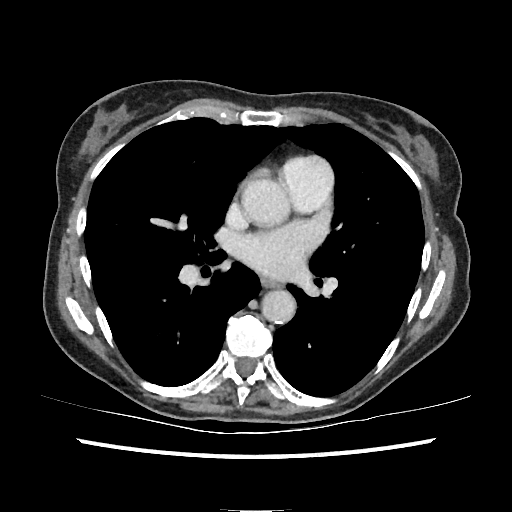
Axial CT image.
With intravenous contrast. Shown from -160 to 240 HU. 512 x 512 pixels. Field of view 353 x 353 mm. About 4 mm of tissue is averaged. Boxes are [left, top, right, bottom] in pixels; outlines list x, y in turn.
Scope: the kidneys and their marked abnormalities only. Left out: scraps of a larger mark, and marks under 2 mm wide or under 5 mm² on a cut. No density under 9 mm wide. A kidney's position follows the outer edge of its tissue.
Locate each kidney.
No kidney is on this slice, which lies roughly 12 cm above the level of the kidneys.
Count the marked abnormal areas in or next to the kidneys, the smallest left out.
None.